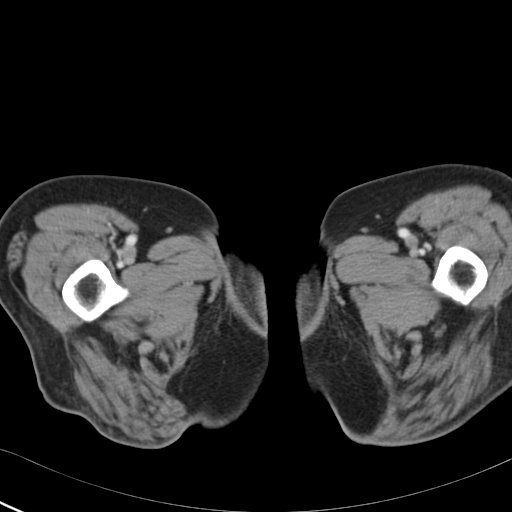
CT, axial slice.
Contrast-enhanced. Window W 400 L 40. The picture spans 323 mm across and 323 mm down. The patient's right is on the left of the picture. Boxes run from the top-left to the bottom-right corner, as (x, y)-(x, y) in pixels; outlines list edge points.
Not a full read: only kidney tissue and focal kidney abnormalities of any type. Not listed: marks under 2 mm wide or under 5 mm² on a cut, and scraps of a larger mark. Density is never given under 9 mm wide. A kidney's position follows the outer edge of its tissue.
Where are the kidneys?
The slice lies below the level of the kidneys, by roughly 23 cm; no kidney tissue is cut.
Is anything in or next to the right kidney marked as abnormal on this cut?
No.
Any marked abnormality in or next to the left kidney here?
No.